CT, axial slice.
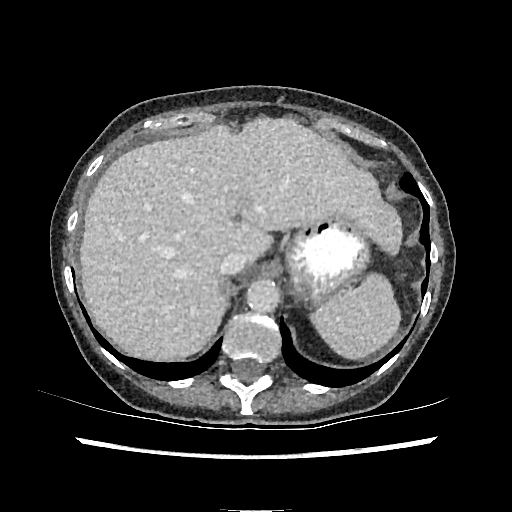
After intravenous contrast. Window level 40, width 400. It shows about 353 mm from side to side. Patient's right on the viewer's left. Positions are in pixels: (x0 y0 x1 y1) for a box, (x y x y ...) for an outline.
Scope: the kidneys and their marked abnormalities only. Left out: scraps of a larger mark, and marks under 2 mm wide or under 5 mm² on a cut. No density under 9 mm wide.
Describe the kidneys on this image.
The slice lies above the level of the kidneys, by less than 3 cm; no kidney tissue is cut.